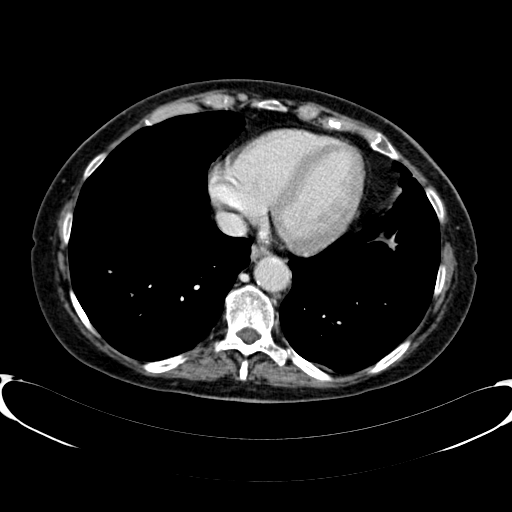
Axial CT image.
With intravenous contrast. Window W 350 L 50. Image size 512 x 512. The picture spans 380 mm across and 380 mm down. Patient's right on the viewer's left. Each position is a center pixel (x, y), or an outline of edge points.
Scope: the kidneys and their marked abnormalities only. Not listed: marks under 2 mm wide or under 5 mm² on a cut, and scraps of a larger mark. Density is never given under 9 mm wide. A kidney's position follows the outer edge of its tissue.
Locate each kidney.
No kidney is on this slice, which lies roughly 10 cm above the level of the kidney.
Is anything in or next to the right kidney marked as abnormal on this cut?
No.
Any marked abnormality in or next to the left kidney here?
No.